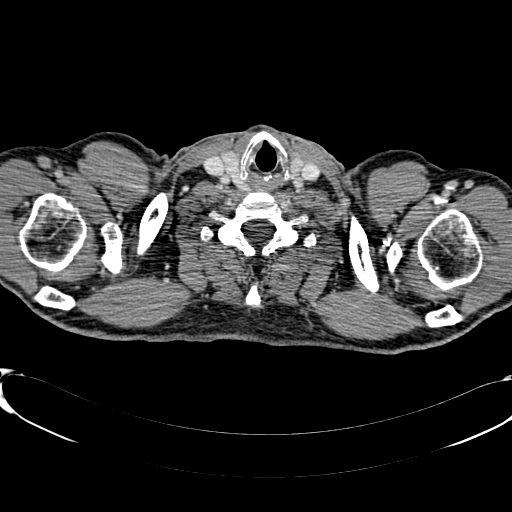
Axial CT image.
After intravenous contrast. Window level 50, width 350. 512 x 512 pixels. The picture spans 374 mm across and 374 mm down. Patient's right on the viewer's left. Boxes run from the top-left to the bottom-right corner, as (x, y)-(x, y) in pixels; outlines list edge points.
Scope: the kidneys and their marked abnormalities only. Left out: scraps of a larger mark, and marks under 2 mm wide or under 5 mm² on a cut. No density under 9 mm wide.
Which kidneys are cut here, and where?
No kidney is on this slice, which lies about 28 cm above the level of the kidneys.
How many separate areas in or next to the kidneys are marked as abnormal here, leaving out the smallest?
None.